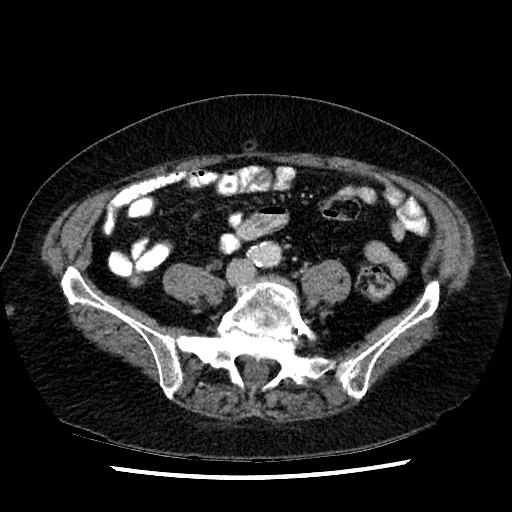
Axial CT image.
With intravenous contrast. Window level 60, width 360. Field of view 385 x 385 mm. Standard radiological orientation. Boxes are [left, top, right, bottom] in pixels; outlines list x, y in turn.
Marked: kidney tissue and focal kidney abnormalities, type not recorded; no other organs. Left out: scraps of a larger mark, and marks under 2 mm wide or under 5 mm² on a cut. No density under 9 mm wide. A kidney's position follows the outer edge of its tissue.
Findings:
This slice is about 5 cm below the level of the kidneys and shows no kidney.